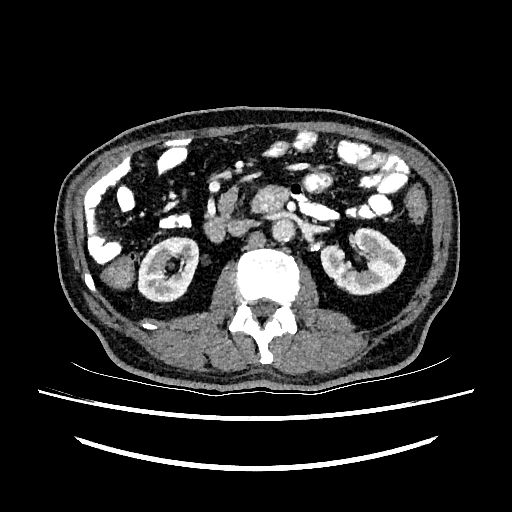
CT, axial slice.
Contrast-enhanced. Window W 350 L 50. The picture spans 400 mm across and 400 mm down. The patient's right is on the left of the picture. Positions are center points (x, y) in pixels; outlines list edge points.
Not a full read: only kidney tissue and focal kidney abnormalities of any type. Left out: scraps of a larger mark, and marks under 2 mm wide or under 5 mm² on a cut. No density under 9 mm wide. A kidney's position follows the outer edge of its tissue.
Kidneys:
Right kidney tissue: outline (170, 238) (191, 239) (192, 242) (196, 243) (197, 248) (199, 248) (199, 259) (194, 272) (193, 279) (190, 281) (190, 286) (186, 293) (182, 297) (174, 299) (174, 301) (156, 302) (150, 300) (147, 296) (143, 295) (142, 291) (138, 289) (139, 270) (141, 264) (143, 263) (149, 251). Left kidney tissue: outline (358, 228) (371, 228) (383, 233) (404, 254) (406, 259) (402, 274) (397, 278) (397, 280) (394, 283) (382, 291) (368, 295) (349, 295) (349, 293) (346, 293) (339, 289) (334, 284) (334, 280) (331, 279) (324, 271) (321, 261) (322, 250) (327, 246) (335, 245) (338, 246) (343, 252) (344, 265) (355, 269) (358, 272) (366, 272) (370, 268) (367, 256) (358, 248) (354, 239) (356, 230).
No lesion is recorded in either kidney on this cut.